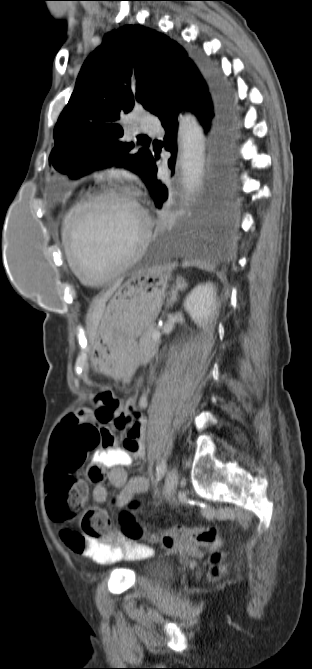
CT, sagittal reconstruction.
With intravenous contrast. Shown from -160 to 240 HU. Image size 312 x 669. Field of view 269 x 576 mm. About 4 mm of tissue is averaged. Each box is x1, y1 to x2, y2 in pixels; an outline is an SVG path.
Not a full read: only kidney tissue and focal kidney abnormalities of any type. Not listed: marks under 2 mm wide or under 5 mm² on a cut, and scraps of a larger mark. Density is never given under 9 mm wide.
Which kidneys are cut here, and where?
Left kidney tissue: x1=182 y1=281 x2=219 y2=326.
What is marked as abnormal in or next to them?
The left kidney shows no marked lesion here.